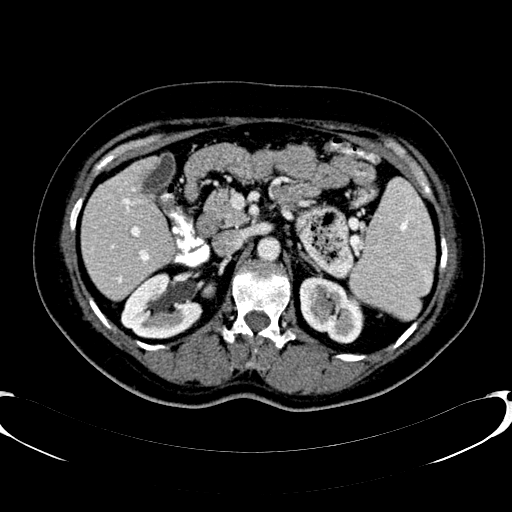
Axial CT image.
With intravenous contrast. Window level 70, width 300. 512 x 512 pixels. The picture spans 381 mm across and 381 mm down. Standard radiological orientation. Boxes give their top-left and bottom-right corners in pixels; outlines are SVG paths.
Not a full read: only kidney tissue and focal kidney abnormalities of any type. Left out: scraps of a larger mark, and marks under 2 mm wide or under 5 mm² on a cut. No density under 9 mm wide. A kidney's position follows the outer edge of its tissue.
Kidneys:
Right kidney tissue: in two parts, outline M158 274H169L170 284L160 297L148 303L145 307V309L148 312L152 314L162 315L165 313L172 314L178 305H183L188 301L200 305L202 307V314L201 317L189 328L177 335L168 338H141L138 337L133 330L127 329L122 325V312L124 306L132 294L143 283Z and x1=200 y1=282 x2=219 y2=300, cut through its middle third. Left kidney tissue: x1=298 y1=276 x2=365 y2=345, at the level of its upper third.
No focal abnormality is marked in either kidney on this image.